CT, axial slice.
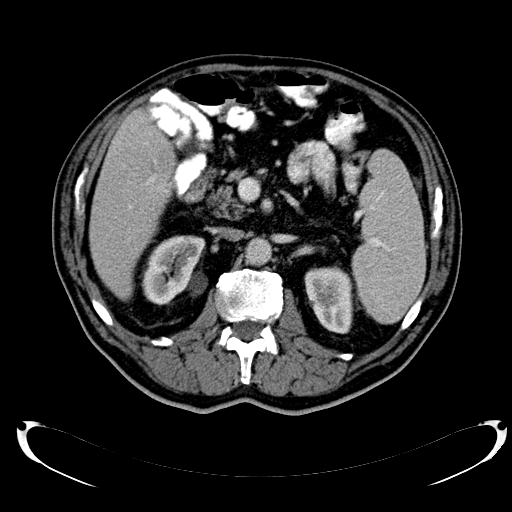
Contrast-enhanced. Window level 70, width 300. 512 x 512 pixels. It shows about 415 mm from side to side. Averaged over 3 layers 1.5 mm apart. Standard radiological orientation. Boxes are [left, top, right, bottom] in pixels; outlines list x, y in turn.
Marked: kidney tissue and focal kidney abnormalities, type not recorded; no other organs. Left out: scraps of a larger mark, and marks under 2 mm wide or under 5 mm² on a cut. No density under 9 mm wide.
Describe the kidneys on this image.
Right kidney tissue: outline [173, 237, 196, 237, 202, 239, 204, 243, 206, 240, 204, 258, 193, 271, 186, 287, 178, 295, 165, 304, 156, 304, 150, 302, 145, 293, 143, 285, 145, 265, 153, 250, 162, 241], cut through its upper third. Left kidney tissue: outline [321, 268, 341, 269, 349, 276, 350, 282, 352, 283, 353, 322, 352, 327, 346, 334, 332, 332, 323, 327, 321, 323, 318, 321, 315, 312, 313, 311, 314, 303, 308, 299, 305, 275, 307, 271, 311, 269], at the level of its upper third.
| Finding and side | Description | Size on this cut | Attenuation | Position |
|---|---|---|---|---|
| focal abnormality, right kidney | posteromedial part | 2.0 x 1.4 cm | average density 10 HU, close to water in density | [189, 271, 208, 297] |
| focal abnormality, left kidney | medial part | 0.5 x 0.4 cm | - | [308, 300, 315, 308] |